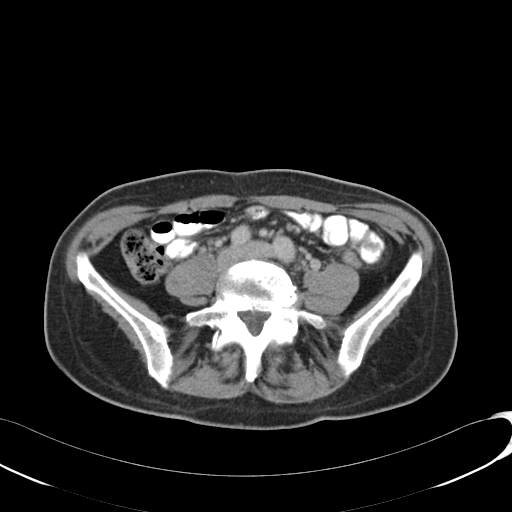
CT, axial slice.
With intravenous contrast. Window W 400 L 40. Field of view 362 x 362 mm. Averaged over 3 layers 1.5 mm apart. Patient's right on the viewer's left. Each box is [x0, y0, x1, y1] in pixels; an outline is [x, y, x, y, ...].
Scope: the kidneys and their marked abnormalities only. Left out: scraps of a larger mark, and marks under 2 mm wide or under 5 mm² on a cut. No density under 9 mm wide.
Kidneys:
This slice is about 5 cm below the level of the kidneys and shows no kidney.